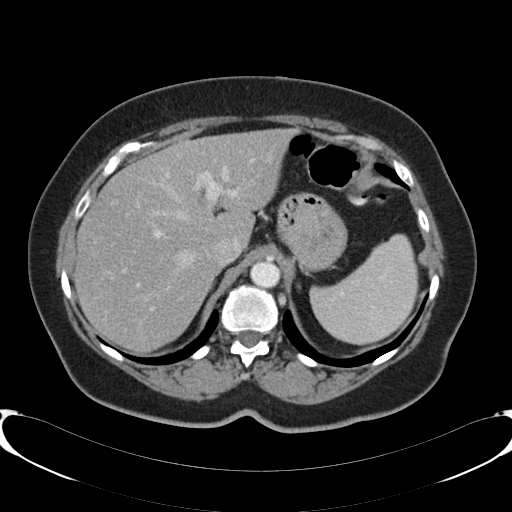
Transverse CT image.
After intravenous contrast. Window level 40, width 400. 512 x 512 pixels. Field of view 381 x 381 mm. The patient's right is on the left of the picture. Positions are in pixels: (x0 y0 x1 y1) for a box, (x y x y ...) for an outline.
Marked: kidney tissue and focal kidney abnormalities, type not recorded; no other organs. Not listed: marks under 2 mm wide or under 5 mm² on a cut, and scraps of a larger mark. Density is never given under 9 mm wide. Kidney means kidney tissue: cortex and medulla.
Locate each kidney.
The slice lies above the level of the kidneys, by less than 3 cm; no kidney tissue is cut.
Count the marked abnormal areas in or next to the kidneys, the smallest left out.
None.